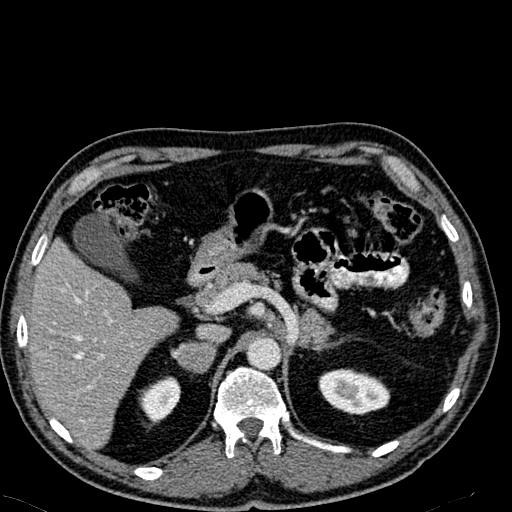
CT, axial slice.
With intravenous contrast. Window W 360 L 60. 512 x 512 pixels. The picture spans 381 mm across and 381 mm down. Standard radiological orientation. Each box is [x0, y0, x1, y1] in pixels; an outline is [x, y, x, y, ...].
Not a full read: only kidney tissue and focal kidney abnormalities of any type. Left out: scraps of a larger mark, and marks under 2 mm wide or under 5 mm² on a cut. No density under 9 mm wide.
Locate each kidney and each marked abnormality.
Right kidney tissue: outline [167, 379, 175, 379, 179, 384, 180, 398, 177, 401, 175, 407, 169, 412, 168, 415, 160, 419, 159, 421, 153, 421, 142, 409, 141, 396, 148, 388], cut through its upper pole. Left kidney tissue: outline [340, 370, 353, 371, 357, 374, 367, 375, 371, 378, 379, 380, 387, 388, 388, 393, 390, 394, 388, 402, 380, 409, 369, 411, 368, 413, 364, 414, 351, 414, 347, 413, 346, 411, 337, 409, 325, 398, 320, 388, 320, 379, 321, 376, 327, 374, 328, 372], cut through its upper pole.
No focal abnormality is recorded in either kidney on this cut.